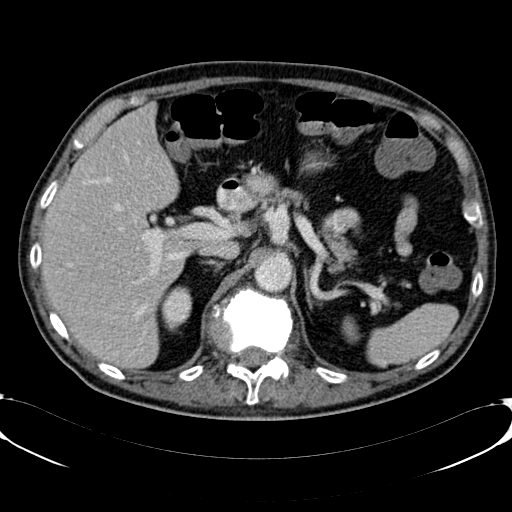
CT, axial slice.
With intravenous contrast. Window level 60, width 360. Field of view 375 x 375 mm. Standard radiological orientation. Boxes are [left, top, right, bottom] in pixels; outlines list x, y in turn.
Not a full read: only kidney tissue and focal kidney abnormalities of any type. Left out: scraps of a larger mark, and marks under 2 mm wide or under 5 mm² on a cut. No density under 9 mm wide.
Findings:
Right kidney tissue: [160, 286, 194, 328]; the slice crosses its upper pole. Left kidney tissue: [342, 321, 358, 339].
No focal abnormality is marked in either kidney on this image.